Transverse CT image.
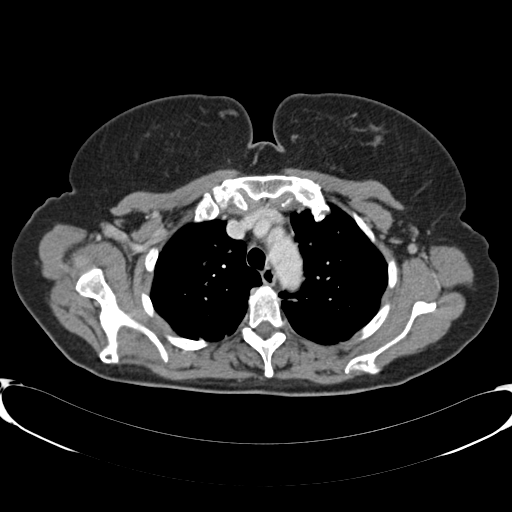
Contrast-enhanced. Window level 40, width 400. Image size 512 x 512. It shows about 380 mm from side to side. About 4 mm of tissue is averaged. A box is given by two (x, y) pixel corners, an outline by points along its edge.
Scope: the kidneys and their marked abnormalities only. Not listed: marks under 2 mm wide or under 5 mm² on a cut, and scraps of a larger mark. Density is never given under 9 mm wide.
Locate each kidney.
No kidney is on this slice, which lies about 16 cm above the level of the kidneys.
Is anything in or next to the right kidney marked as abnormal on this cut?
No.
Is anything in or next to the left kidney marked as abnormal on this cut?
No.